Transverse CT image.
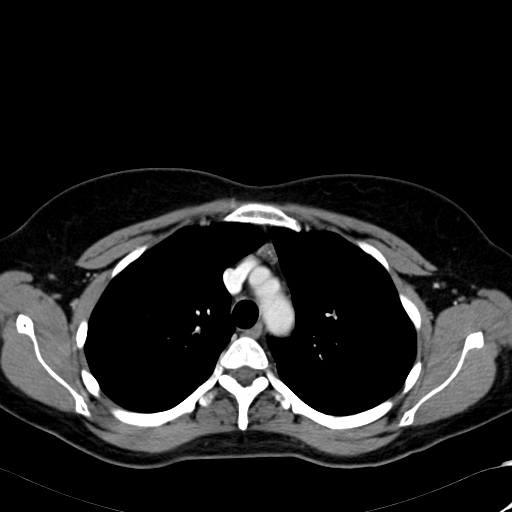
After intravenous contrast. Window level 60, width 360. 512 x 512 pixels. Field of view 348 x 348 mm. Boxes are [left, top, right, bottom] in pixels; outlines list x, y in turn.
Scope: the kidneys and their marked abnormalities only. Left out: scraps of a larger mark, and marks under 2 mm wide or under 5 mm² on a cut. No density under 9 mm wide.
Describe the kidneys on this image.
No kidney is on this slice, which lies roughly 19 cm above the level of the kidneys.